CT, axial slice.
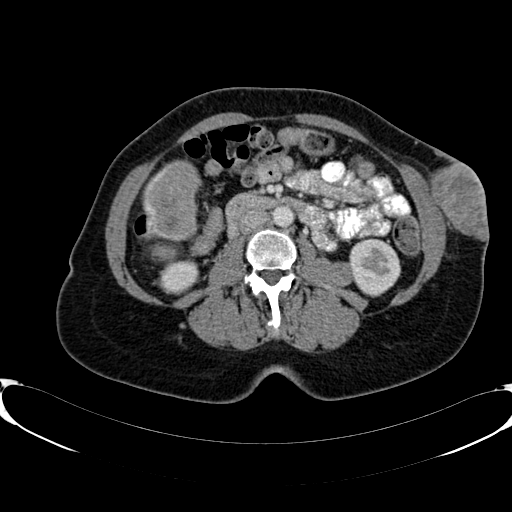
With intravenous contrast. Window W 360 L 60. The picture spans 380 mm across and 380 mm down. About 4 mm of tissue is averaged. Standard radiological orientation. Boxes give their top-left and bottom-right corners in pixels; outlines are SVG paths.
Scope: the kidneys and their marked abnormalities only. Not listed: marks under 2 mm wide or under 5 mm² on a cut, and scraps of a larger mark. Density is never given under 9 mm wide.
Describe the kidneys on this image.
Right kidney tissue: x1=158 y1=259 x2=201 y2=296; the slice crosses its lower third. Left kidney x1=348 y1=236 x2=402 y2=298; the slice crosses its lower third.
No focal lesion is recorded in either kidney on this cut.